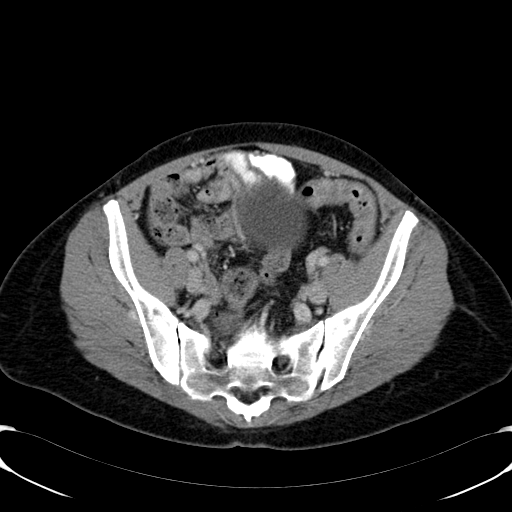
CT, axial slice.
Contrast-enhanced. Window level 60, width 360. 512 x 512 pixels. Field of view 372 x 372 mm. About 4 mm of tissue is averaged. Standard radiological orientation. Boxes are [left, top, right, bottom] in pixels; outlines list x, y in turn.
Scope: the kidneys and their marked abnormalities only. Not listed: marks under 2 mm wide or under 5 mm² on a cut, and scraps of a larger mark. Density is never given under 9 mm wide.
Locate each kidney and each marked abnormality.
This slice is roughly 8 cm below the level of the kidneys and shows no kidney.